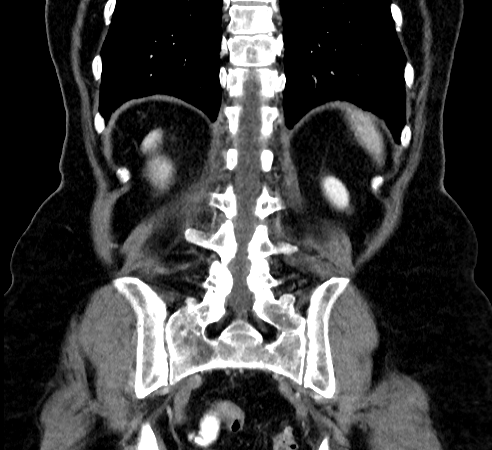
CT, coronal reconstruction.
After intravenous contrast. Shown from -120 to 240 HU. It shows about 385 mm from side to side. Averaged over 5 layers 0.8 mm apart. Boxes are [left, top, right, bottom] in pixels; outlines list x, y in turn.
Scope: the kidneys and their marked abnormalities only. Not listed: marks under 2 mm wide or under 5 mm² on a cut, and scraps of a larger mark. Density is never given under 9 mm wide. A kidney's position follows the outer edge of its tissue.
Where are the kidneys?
Right kidney tissue: in two parts, outline [155, 131, 160, 132, 160, 139, 158, 143, 155, 148, 151, 150, 145, 150, 144, 149, 144, 141, 151, 133] and outline [156, 161, 168, 161, 169, 162, 171, 177, 167, 178, 163, 182, 155, 181, 151, 177, 150, 174, 151, 168, 154, 162]. Left kidney tissue: [322, 175, 351, 210].
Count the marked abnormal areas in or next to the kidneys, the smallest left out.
None.
No focal abnormality is marked in either kidney on this image.